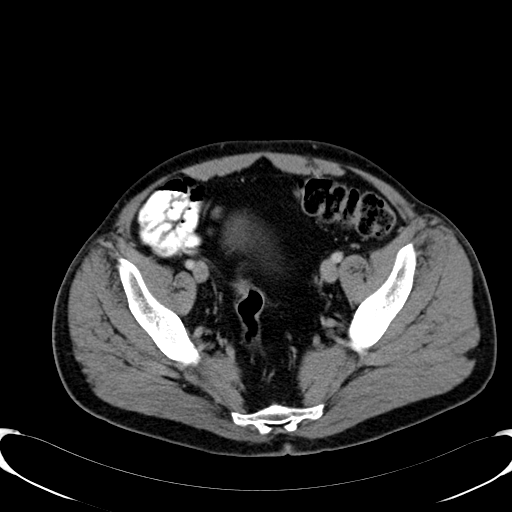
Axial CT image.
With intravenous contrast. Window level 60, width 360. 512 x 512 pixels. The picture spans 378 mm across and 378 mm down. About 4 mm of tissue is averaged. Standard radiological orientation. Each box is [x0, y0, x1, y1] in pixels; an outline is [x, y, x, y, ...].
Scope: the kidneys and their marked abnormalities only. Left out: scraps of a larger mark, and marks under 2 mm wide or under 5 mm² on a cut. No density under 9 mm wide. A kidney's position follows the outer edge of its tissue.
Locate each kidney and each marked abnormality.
No kidney is on this slice, which lies about 9 cm below the level of the kidney.